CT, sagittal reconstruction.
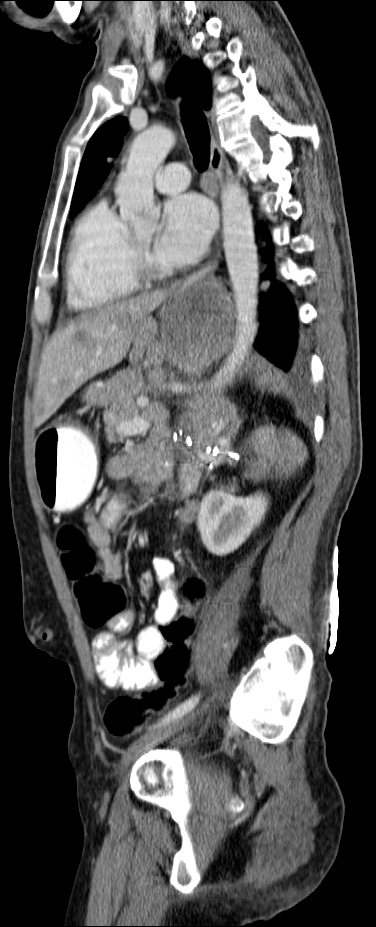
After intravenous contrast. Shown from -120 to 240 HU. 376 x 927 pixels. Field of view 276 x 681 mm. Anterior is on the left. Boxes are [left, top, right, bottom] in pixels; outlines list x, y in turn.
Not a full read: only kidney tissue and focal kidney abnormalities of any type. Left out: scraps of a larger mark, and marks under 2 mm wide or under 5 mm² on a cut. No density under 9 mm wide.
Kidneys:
The left renal parenchyma is at [196, 490, 267, 557].